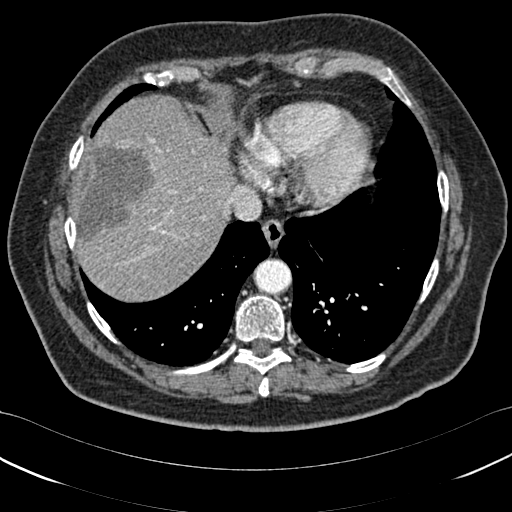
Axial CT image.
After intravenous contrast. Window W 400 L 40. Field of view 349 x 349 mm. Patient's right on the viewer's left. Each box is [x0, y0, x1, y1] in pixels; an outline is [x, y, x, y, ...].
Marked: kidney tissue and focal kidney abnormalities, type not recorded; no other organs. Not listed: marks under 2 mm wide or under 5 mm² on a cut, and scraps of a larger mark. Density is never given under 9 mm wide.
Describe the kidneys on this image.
This slice is about 4 cm above the level of the kidneys and shows no kidney.